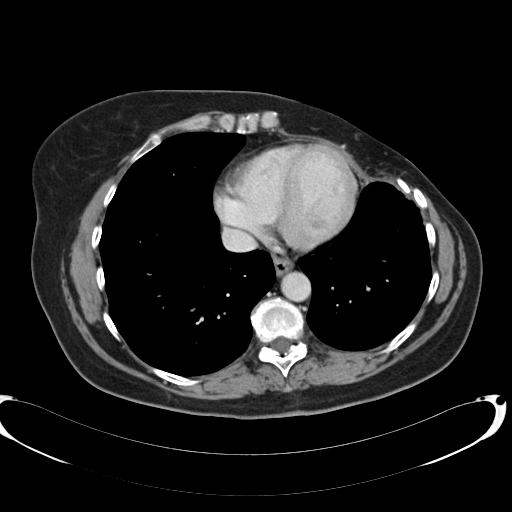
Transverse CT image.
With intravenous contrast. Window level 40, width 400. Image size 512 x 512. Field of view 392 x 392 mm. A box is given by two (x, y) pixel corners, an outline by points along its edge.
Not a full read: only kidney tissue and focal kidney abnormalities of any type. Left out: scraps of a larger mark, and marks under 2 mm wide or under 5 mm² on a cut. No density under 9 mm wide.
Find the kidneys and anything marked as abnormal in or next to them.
This slice is about 7 cm above the level of the kidneys and shows no kidney.